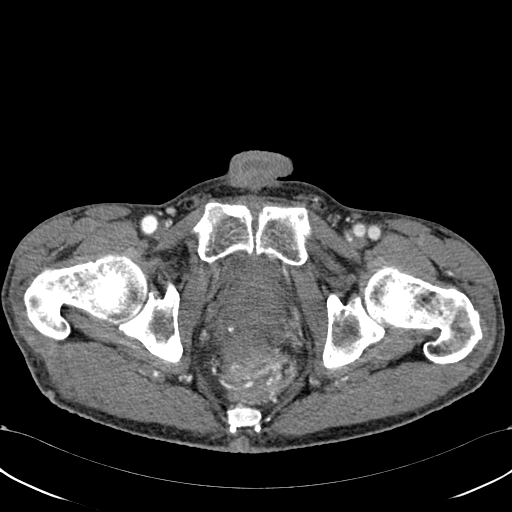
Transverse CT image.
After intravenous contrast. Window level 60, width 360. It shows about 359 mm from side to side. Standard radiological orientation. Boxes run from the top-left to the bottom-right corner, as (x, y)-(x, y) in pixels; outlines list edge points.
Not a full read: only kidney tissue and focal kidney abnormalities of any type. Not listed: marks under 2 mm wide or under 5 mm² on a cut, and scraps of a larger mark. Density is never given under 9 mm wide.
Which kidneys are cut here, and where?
The slice lies below the level of the kidney, by about 17 cm; no kidney tissue is cut.
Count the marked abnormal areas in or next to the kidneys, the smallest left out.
None.